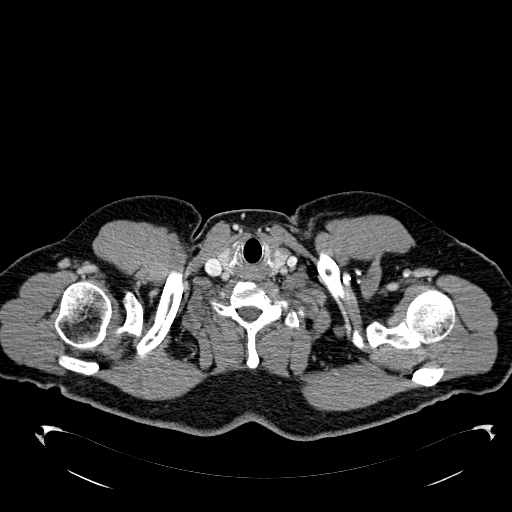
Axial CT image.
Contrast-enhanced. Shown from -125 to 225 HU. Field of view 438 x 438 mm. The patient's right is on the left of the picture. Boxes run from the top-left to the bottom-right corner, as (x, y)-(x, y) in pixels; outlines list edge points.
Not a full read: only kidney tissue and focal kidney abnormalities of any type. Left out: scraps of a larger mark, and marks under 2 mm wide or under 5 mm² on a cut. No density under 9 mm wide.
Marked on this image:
No kidney is on this slice, which lies roughly 29 cm above the level of the kidneys.